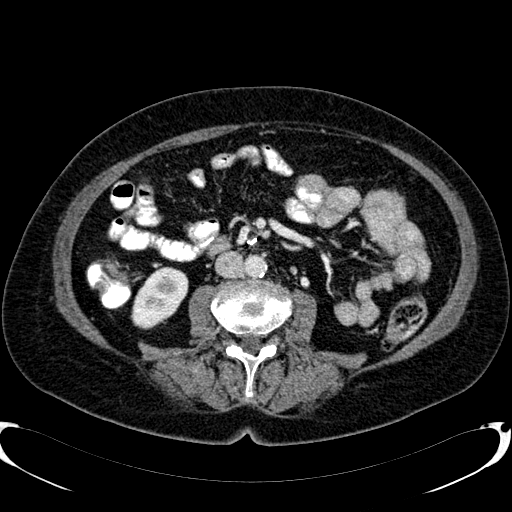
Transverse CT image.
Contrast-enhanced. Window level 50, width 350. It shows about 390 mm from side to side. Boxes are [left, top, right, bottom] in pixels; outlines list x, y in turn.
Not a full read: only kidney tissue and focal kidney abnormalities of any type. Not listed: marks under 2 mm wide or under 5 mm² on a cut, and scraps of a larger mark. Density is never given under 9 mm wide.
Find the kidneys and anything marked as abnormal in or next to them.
Right kidney tissue: outline [163, 268, 177, 269, 184, 273, 186, 279, 188, 280, 188, 291, 186, 292, 185, 297, 180, 303, 179, 307, 177, 308, 175, 314, 170, 316, 164, 322, 160, 323, 158, 326, 152, 328, 139, 327, 134, 323, 133, 320, 133, 307, 135, 298, 137, 297, 138, 291, 142, 287, 144, 282, 152, 274]; the slice crosses its lower pole. No left kidney on this image.
The right kidney shows no marked focal abnormality here.